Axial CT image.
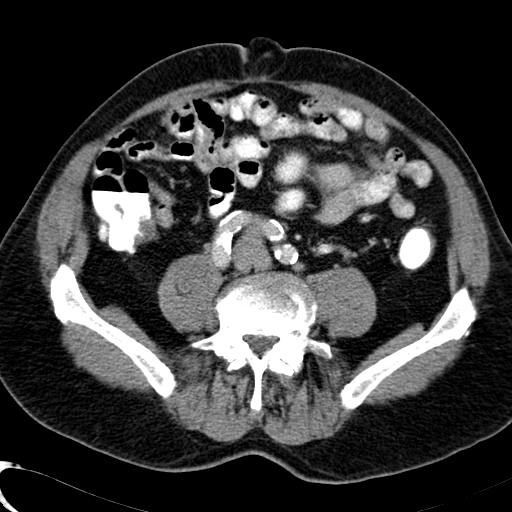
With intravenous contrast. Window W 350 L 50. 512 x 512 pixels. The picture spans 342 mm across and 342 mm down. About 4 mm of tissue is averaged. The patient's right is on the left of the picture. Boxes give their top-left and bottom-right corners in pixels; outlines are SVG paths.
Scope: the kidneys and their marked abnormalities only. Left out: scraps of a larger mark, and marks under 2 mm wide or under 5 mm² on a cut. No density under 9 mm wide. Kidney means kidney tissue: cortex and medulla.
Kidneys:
This slice is less than 3 cm below the level of the kidneys and shows no kidney.